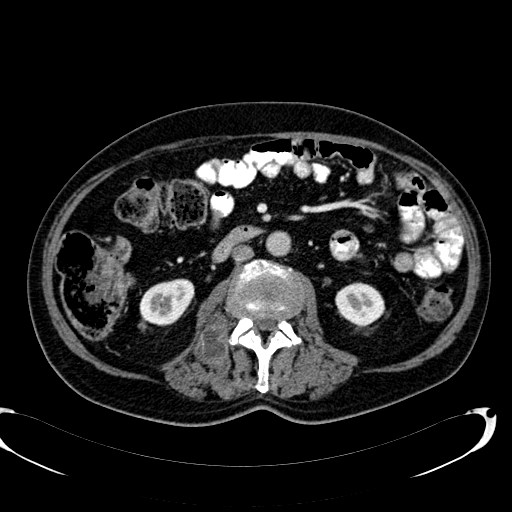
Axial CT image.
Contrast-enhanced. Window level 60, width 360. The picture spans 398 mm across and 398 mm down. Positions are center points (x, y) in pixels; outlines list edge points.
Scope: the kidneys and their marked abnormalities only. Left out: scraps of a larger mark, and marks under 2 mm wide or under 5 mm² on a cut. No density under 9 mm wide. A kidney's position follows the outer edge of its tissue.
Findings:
Right kidney tissue: outline (180, 279) (190, 281) (194, 287) (192, 300) (181, 317) (175, 322) (166, 326) (155, 325) (145, 320) (140, 312) (140, 306) (146, 292) (153, 286) (162, 282); the slice crosses its lower pole. Left kidney tissue: outline (356, 283) (367, 284) (376, 289) (384, 303) (384, 311) (381, 316) (373, 322) (366, 325) (358, 325) (346, 319) (340, 313) (336, 303) (336, 296) (342, 289), cut through its lower pole.
- The right kidney has a focal abnormality of 6 mm, posterolateral part, at center (142, 327).
The left kidney shows no marked focal abnormality here.